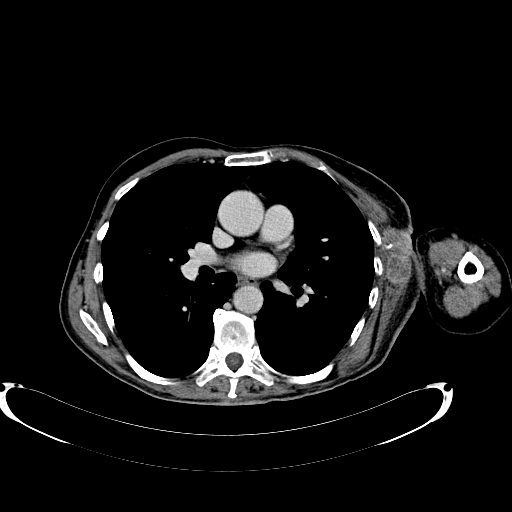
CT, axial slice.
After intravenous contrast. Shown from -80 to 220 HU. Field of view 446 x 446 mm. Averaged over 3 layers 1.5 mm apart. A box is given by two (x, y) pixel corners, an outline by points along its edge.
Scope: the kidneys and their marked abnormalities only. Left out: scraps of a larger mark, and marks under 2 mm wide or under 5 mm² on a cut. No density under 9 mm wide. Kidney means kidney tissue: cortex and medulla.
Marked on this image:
The slice lies above the level of the kidneys, by roughly 15 cm; no kidney tissue is cut.